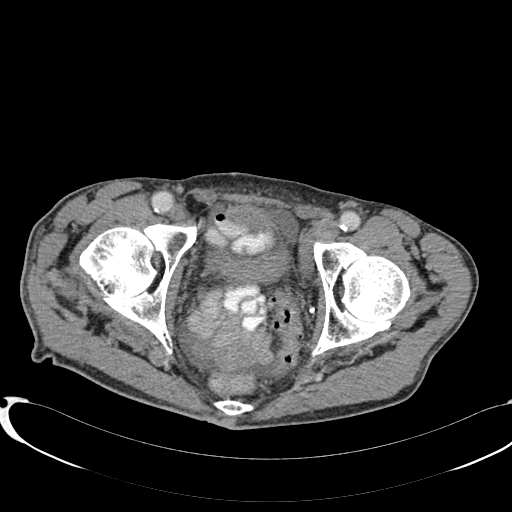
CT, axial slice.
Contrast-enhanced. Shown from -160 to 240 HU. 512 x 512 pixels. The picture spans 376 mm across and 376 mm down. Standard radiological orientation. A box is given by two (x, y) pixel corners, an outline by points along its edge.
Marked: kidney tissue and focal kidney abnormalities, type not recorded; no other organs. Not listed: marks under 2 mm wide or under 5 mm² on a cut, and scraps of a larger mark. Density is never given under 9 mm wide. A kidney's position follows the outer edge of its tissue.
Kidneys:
No kidney is on this slice, which lies roughly 18 cm below the level of the kidneys.